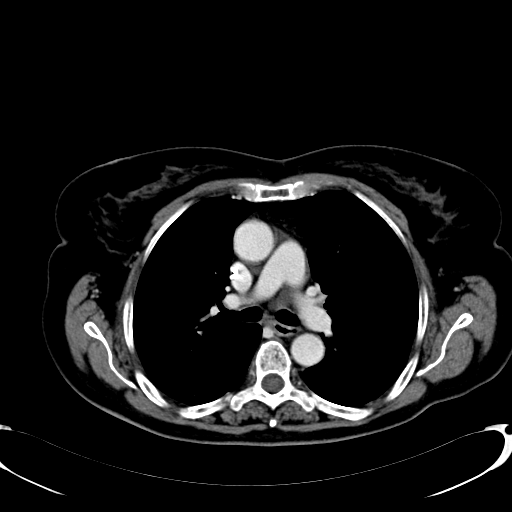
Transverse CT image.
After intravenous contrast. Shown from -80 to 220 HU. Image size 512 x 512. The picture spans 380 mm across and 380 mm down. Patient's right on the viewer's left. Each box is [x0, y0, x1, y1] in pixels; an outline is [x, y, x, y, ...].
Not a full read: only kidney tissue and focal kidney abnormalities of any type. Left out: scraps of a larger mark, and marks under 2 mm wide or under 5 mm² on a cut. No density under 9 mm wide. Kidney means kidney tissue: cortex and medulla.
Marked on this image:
This slice is roughly 15 cm above the level of the kidneys and shows no kidney.